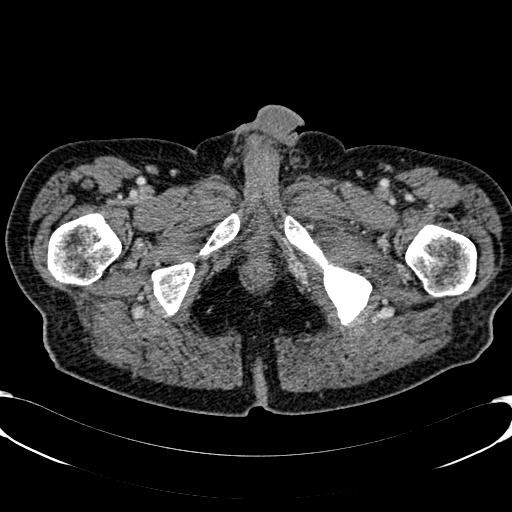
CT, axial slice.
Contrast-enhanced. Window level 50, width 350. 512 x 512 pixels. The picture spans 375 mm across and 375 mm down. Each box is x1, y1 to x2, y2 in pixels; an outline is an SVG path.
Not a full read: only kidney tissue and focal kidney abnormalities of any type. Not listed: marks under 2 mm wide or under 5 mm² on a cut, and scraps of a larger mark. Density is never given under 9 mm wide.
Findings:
This slice is roughly 22 cm below the level of the kidneys and shows no kidney.